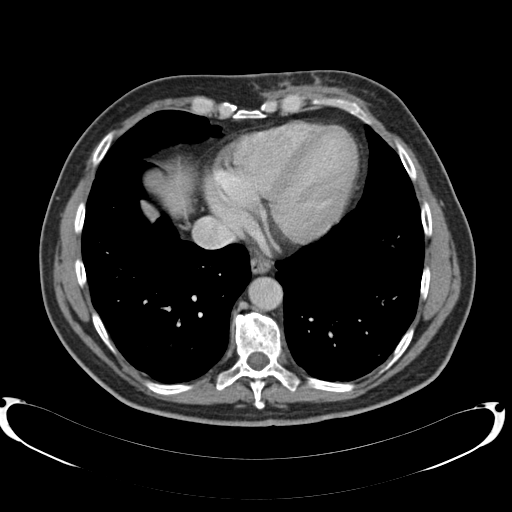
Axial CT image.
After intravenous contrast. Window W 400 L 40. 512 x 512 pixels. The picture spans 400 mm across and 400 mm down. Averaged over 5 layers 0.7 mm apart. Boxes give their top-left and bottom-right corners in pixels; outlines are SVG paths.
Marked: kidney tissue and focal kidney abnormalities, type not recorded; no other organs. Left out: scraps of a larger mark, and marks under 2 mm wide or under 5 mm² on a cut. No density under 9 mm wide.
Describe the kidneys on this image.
No kidney is on this slice, which lies roughly 5 cm above the level of the kidneys.